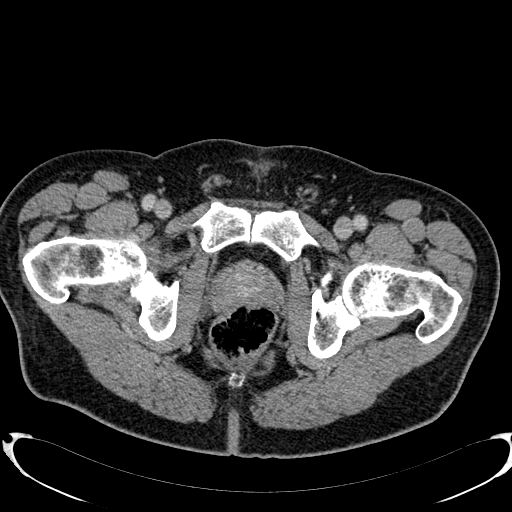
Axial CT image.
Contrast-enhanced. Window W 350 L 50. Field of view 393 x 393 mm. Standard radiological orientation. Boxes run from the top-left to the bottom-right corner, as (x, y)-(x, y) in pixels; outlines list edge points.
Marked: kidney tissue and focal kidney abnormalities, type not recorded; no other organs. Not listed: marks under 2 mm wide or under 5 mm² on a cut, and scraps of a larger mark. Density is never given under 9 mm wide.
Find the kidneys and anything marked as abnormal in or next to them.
No kidney is on this slice, which lies roughly 19 cm below the level of the kidneys.